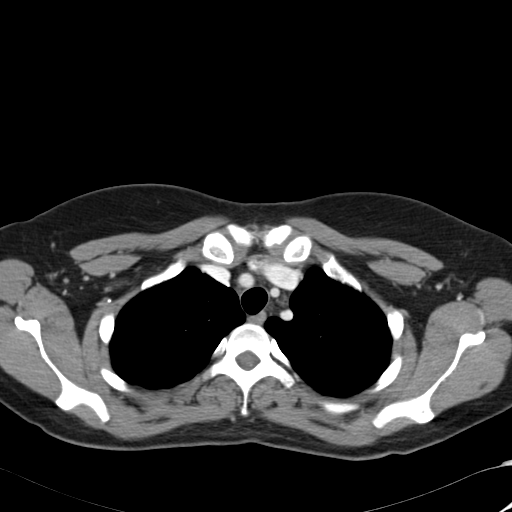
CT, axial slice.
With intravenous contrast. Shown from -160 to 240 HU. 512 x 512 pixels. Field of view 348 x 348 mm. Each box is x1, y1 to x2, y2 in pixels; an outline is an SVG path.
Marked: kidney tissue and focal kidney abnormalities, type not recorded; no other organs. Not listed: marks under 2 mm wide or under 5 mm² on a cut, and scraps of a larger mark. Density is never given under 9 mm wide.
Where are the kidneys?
This slice is roughly 22 cm above the level of the kidneys and shows no kidney.
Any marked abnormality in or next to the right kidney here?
No.
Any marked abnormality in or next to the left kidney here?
No.